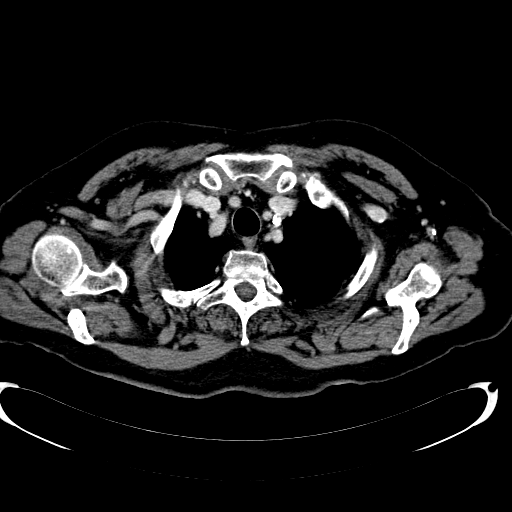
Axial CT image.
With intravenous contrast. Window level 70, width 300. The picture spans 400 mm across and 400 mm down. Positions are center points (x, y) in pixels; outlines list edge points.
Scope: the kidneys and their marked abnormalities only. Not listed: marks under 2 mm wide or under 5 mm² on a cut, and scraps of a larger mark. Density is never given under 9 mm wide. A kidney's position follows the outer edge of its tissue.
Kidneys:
This slice is about 27 cm above the level of the kidneys and shows no kidney.